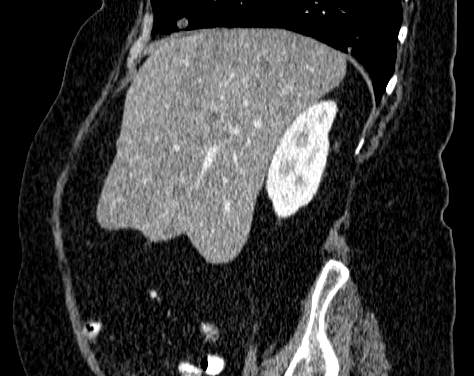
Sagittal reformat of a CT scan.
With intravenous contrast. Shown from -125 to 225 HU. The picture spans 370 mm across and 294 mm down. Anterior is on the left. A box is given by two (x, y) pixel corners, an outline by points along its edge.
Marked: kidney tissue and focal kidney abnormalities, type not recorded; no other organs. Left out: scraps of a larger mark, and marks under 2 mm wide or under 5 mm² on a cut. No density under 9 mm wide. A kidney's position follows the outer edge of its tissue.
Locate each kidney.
Right kidney tissue: (266, 100)-(339, 218).
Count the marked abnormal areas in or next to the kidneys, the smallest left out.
None.
No abnormality is recorded in the right kidney on this cut.